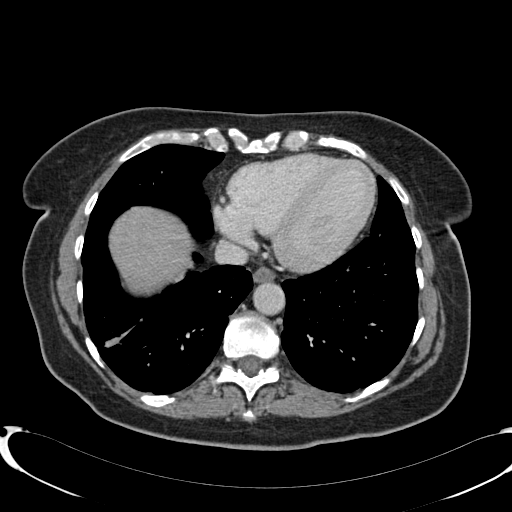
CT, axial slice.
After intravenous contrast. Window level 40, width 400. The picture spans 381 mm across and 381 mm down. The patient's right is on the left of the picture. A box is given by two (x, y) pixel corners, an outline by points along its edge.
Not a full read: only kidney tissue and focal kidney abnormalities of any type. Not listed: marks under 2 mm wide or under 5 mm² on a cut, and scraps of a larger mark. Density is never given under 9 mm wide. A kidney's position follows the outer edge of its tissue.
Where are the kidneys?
No kidney is on this slice, which lies about 6 cm above the level of the kidneys.
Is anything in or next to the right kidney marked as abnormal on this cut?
No.
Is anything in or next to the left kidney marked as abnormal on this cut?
No.